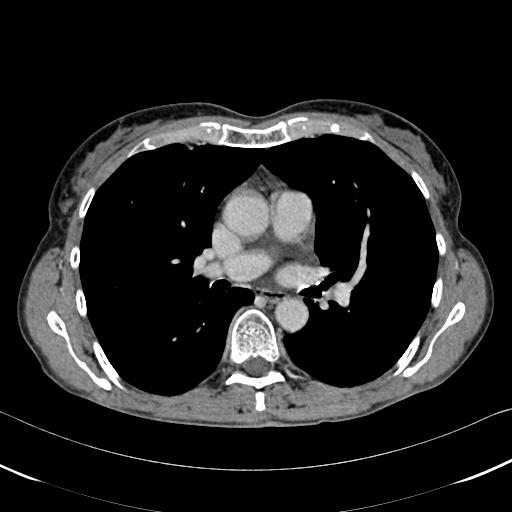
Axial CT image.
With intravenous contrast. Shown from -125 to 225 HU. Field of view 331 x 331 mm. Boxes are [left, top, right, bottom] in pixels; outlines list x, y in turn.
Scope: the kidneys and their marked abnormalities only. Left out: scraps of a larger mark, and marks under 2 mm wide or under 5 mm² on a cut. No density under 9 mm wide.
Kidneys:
The slice lies above the level of the kidneys, by roughly 14 cm; no kidney tissue is cut.